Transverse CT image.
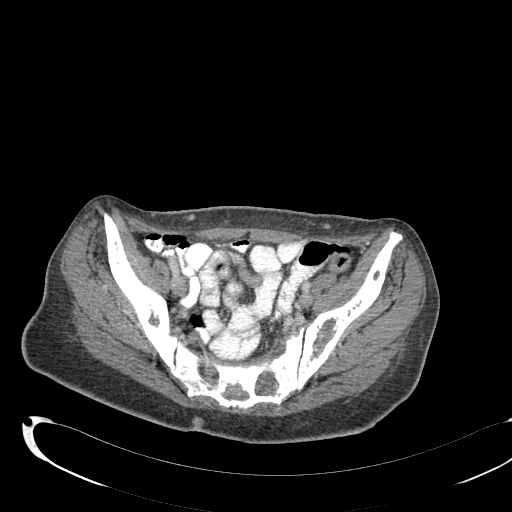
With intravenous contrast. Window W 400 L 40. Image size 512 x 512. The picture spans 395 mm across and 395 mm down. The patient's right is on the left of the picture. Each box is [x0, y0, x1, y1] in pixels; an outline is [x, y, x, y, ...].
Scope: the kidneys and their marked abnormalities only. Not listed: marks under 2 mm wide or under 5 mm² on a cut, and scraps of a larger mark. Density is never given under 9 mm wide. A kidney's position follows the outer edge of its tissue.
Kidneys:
No kidney is on this slice, which lies roughly 8 cm below the level of the kidneys.